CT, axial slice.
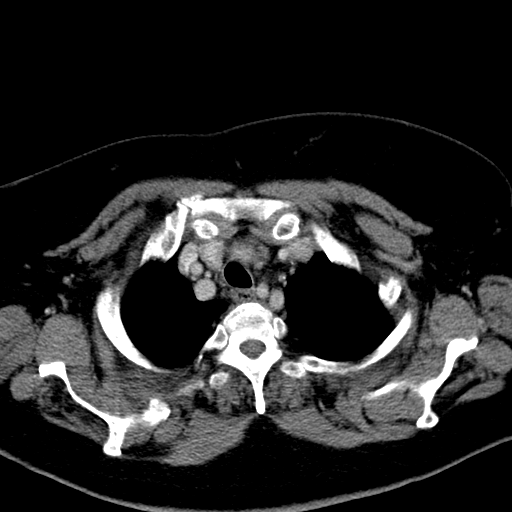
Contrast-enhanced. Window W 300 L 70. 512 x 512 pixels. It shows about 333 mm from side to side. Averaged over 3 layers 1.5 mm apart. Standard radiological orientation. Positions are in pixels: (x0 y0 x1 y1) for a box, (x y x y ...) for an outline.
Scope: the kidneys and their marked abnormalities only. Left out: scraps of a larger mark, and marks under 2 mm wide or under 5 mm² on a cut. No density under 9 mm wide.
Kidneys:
This slice is about 22 cm above the level of the kidneys and shows no kidney.